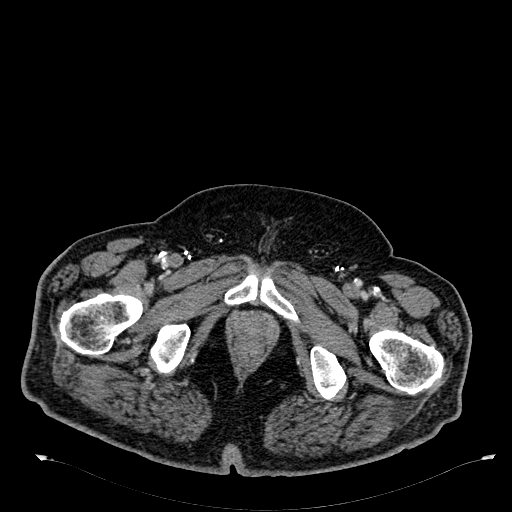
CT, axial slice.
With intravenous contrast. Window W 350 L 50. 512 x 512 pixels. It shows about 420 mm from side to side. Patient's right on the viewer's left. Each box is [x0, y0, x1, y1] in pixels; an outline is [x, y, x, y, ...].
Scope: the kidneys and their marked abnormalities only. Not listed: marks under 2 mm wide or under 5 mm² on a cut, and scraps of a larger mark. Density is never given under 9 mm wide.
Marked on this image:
This slice is about 23 cm below the level of the kidneys and shows no kidney.